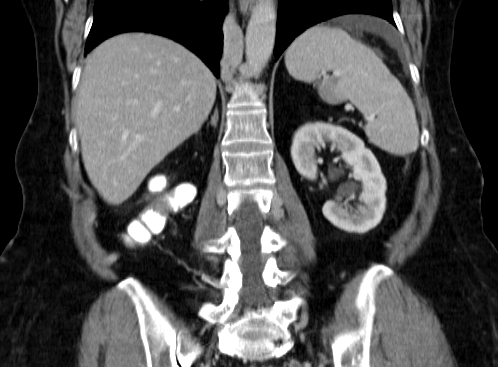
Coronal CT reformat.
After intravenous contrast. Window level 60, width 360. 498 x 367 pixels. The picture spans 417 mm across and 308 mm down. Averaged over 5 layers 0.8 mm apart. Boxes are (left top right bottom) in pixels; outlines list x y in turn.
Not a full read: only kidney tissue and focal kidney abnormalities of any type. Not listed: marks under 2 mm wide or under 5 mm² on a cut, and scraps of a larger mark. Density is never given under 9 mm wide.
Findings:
The right kidney is absent. Left kidney tissue: outline (316 122 332 123 339 125 341 127 345 127 356 134 361 138 364 144 374 154 381 167 382 173 387 183 386 209 380 223 364 234 356 234 357 233 355 231 353 233 343 231 333 225 323 213 324 204 329 199 333 199 341 204 346 204 353 209 361 203 362 184 360 181 356 180 354 171 345 162 340 152 332 148 329 142 328 142 319 150 315 158 317 161 318 174 314 181 310 181 302 177 296 170 291 154 294 135 302 125).
- Area marked in the left renal sinus, at (324 164 344 182); seen only at its margin on this cut; like every area marked in the sinus, possibly part of the collecting system rather than a lesion.
- Marked area at the sinus of the left kidney, at (338 180 356 196); attenuation near 15 HU, near water density.